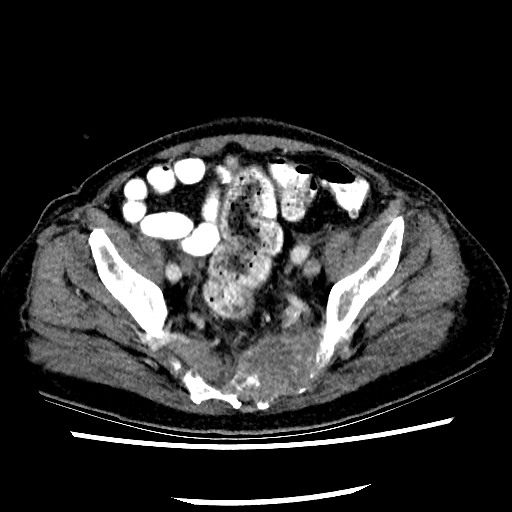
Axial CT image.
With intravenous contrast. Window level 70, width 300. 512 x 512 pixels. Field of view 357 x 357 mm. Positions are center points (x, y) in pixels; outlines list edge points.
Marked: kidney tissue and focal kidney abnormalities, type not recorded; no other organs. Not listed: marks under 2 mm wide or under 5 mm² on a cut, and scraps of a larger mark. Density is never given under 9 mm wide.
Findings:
The slice lies below the level of the kidneys, by roughly 6 cm; no kidney tissue is cut.